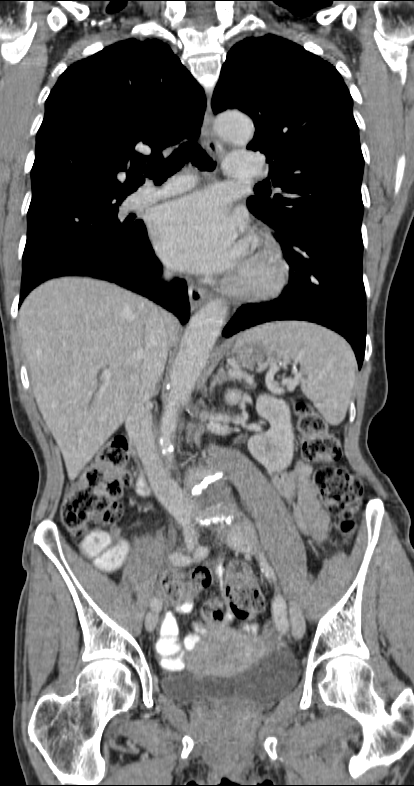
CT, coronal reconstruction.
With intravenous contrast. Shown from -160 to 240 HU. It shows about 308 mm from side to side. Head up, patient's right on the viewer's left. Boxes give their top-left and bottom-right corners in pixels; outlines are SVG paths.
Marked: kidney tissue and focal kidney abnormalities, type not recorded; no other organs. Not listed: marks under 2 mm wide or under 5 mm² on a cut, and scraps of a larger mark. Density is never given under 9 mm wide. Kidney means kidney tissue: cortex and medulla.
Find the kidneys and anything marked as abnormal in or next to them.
The right kidney is not seen on this cut. Left kidney tissue: in two parts, outline M227 389H242L239 403L236 405H226L225 397Z and outline M259 393H267L269 395H273L278 399H281L287 405L291 413V428L293 430L292 442L294 455L289 467L285 468L280 472H271L260 464L248 451L247 444L250 437L255 433H264L270 426V425L258 415L256 403Z.
No focal abnormality is marked in the left kidney on this image.